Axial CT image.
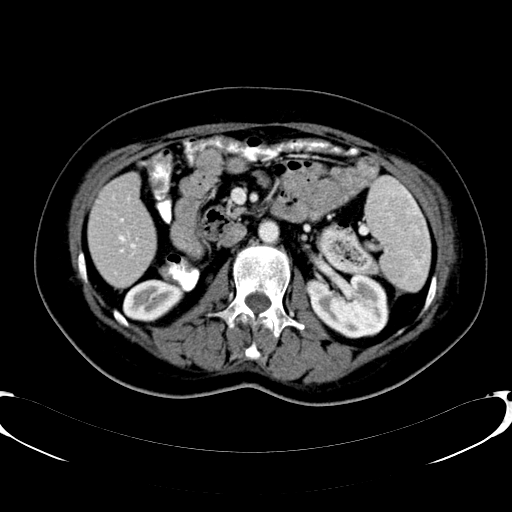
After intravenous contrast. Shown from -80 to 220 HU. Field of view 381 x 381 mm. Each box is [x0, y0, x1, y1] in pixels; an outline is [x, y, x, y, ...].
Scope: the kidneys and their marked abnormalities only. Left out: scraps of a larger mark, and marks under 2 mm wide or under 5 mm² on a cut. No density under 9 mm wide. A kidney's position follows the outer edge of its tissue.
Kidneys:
Right kidney tissue: outline [147, 280, 159, 280, 166, 284, 179, 288, 182, 291, 182, 298, 160, 319, 157, 319, 152, 322, 131, 319, 124, 312, 124, 298, 132, 288], cut through its lower third. Left kidney tissue: outline [355, 276, 365, 276, 379, 283, 383, 288, 386, 297, 388, 319, 384, 328, 373, 335, 364, 337, 346, 336, 332, 329, 320, 320, 312, 307, 310, 296, 306, 290, 306, 285, 309, 282, 321, 282, 328, 286, 339, 298, 349, 302, 357, 298, 351, 288, 352, 278], at the level of its middle third.
No focal abnormality is marked in either kidney on this image.